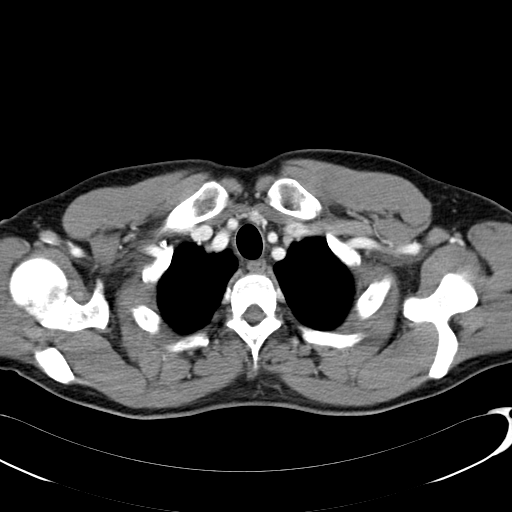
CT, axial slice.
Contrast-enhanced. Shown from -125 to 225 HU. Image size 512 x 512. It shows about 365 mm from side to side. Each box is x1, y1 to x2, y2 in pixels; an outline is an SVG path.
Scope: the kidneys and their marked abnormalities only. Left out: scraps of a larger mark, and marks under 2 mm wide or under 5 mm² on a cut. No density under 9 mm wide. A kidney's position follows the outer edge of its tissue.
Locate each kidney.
No kidney is on this slice, which lies about 26 cm above the level of the kidneys.
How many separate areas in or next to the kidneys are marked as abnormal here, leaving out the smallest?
None.